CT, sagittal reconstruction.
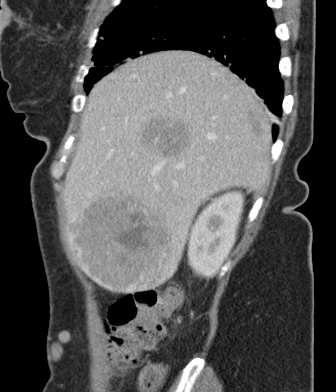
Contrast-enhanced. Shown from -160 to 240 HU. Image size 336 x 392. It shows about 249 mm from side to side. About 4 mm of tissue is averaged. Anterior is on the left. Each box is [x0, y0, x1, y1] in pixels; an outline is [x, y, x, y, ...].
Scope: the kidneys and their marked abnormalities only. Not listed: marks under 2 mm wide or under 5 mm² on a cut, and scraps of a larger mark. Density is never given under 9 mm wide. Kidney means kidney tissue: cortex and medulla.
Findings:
Right kidney [186, 191, 246, 278].
The right kidney shows no marked lesion here.